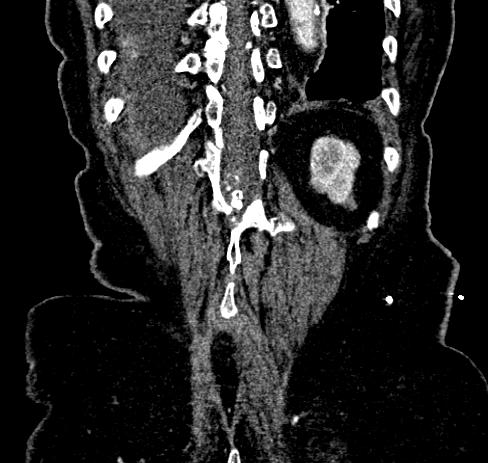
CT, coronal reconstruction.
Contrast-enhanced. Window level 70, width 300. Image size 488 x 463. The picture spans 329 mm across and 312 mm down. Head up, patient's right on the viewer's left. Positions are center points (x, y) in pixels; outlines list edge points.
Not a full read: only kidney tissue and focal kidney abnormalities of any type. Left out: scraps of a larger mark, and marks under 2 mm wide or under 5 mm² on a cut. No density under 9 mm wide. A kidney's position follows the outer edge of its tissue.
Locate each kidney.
No right kidney on this image. Left kidney tissue: outline (322, 137) (334, 137) (345, 143) (349, 143) (358, 151) (359, 166) (355, 173) (355, 182) (353, 185) (352, 193) (355, 207) (352, 210) (347, 210) (340, 204) (334, 202) (323, 190) (316, 187) (313, 182) (312, 171) (310, 169) (312, 149) (313, 145).
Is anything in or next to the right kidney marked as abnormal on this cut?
No.
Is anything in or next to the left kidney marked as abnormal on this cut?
No. No focal lesion is recorded in the left kidney on this cut.